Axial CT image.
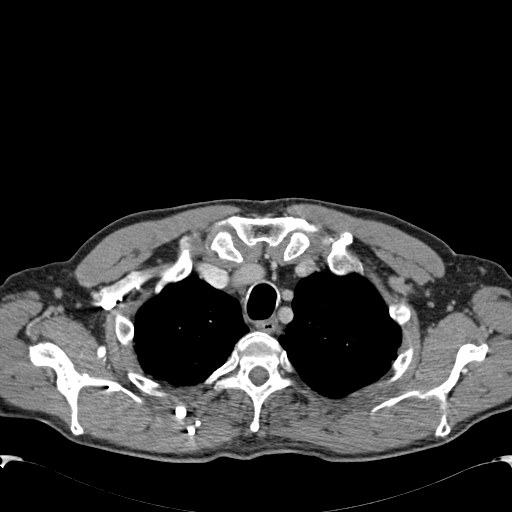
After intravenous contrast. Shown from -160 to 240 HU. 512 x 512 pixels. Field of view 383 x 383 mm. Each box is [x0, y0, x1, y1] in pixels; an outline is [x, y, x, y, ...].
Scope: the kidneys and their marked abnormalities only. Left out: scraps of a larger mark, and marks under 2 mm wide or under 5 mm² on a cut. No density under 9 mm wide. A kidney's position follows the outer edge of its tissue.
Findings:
This slice is about 22 cm above the level of the kidneys and shows no kidney.